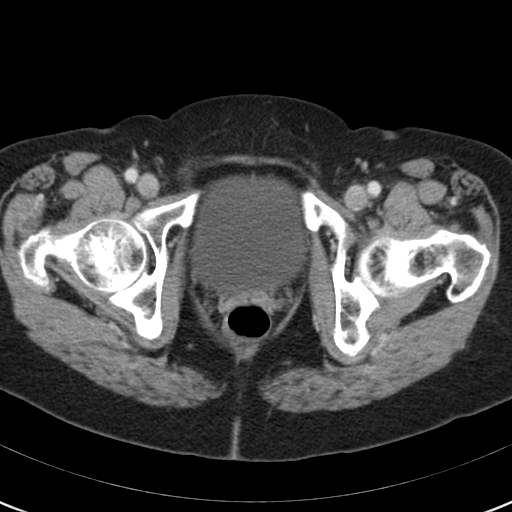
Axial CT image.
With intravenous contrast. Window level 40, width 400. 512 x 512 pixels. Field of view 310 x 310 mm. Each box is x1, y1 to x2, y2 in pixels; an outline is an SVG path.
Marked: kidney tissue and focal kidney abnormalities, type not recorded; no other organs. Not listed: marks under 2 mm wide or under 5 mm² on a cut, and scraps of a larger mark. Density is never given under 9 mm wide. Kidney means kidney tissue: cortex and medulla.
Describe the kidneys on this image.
The slice lies below the level of the kidneys, by about 21 cm; no kidney tissue is cut.